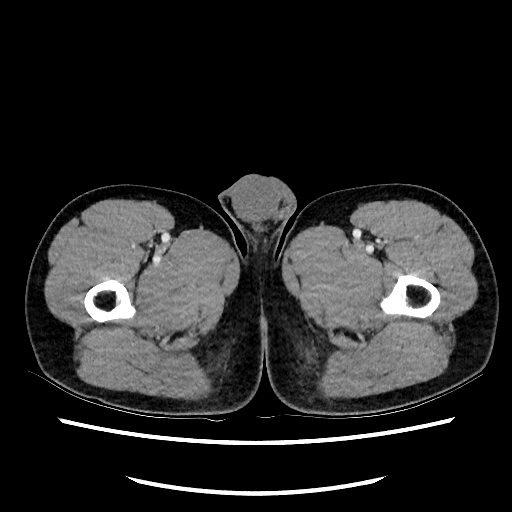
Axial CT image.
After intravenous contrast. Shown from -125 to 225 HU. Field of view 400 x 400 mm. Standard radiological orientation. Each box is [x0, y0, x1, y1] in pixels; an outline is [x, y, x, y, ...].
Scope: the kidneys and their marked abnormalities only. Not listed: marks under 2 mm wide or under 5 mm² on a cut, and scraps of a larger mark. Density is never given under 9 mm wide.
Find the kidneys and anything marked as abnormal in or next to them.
No kidney is on this slice, which lies roughly 27 cm below the level of the kidneys.